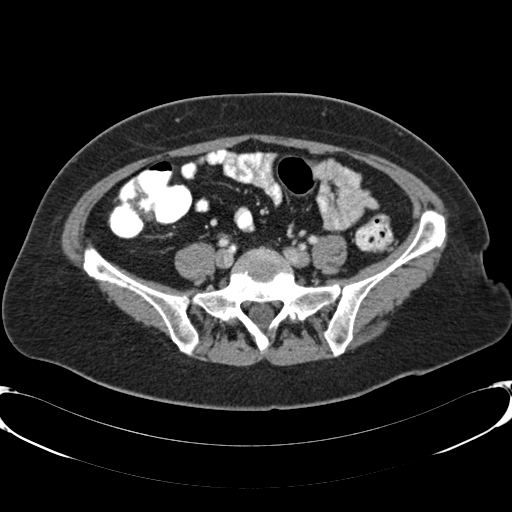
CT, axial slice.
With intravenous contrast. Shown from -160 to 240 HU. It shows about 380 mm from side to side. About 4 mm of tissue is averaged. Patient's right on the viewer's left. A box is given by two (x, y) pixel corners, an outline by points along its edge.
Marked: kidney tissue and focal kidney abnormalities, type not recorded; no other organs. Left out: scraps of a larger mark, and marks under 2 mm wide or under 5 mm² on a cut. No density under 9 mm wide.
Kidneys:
No kidney is on this slice, which lies about 4 cm below the level of the kidney.